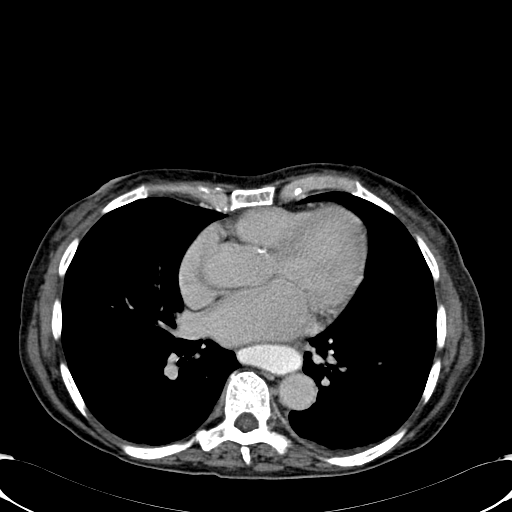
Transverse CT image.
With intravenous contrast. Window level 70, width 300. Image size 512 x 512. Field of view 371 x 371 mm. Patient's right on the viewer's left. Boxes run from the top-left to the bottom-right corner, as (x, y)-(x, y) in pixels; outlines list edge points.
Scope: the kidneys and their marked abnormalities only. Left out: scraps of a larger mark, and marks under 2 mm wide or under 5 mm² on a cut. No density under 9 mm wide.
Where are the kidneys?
No kidney is on this slice, which lies roughly 15 cm above the level of the kidneys.
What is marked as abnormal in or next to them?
None.